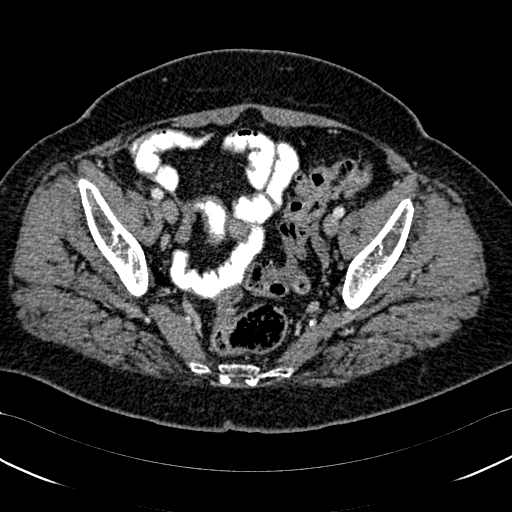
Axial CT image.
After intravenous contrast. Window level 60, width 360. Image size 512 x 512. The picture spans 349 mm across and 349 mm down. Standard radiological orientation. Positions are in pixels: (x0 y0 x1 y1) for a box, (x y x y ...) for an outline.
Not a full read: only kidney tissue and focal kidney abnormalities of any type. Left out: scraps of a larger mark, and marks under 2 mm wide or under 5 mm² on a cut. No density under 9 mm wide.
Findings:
No kidney is on this slice, which lies about 11 cm below the level of the kidneys.